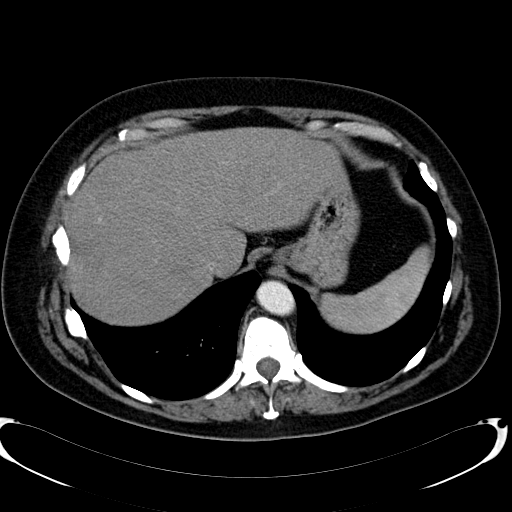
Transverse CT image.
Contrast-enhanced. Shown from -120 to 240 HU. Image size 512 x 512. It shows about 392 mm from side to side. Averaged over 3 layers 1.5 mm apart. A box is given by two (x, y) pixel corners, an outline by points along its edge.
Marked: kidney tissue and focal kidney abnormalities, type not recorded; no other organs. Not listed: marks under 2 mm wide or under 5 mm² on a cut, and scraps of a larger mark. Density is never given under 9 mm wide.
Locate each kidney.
The slice lies above the level of the kidneys, by about 5 cm; no kidney tissue is cut.
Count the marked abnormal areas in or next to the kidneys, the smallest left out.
None.